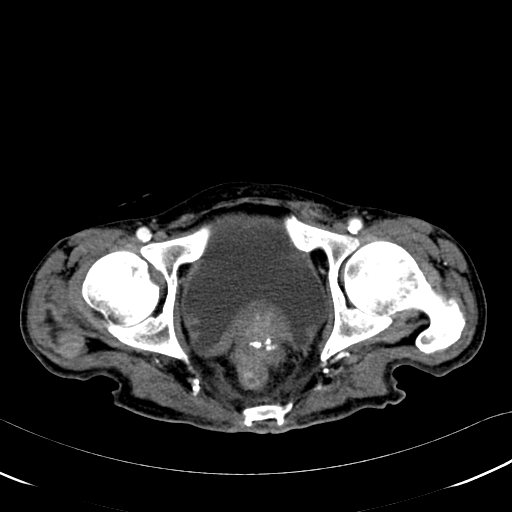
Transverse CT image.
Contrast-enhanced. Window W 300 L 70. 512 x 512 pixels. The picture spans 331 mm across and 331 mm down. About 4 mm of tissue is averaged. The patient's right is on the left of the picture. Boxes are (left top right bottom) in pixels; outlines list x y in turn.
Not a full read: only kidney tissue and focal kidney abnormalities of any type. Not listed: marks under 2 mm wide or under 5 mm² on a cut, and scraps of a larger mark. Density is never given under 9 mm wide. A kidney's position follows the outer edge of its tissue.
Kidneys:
This slice is roughly 19 cm below the level of the kidneys and shows no kidney.